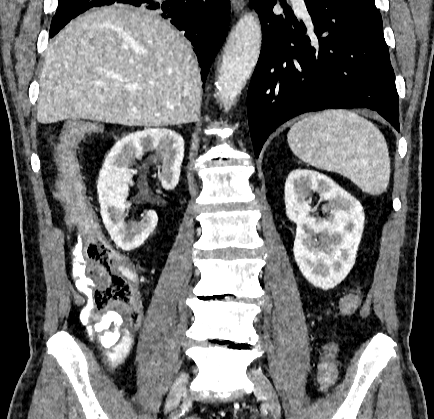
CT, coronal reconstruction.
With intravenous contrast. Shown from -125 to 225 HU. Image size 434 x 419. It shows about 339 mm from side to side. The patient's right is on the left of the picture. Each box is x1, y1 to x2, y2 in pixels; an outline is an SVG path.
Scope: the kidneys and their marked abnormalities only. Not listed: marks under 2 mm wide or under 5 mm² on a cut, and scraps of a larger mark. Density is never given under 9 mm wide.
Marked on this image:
The right renal parenchyma is at x1=94 y1=126 x2=187 y2=253. The left renal parenchyma is at x1=283 y1=167 x2=368 y2=293.
No focal abnormality is marked in either kidney on this image.